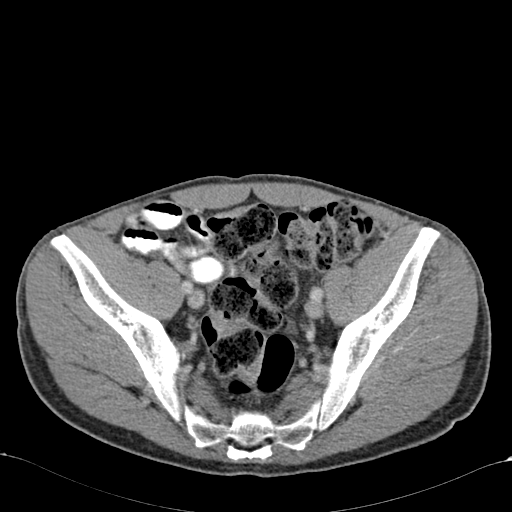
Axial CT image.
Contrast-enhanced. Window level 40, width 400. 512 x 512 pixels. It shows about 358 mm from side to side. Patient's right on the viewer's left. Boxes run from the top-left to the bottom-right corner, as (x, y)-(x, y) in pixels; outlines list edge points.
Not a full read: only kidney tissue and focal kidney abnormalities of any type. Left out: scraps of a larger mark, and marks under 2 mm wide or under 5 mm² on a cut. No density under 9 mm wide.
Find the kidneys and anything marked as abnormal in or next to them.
No kidney is on this slice, which lies roughly 11 cm below the level of the kidney.